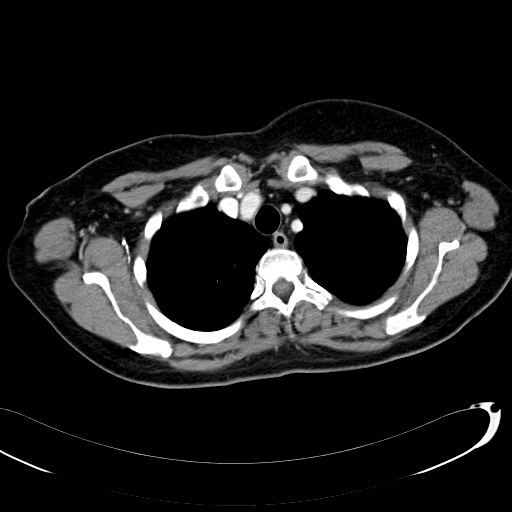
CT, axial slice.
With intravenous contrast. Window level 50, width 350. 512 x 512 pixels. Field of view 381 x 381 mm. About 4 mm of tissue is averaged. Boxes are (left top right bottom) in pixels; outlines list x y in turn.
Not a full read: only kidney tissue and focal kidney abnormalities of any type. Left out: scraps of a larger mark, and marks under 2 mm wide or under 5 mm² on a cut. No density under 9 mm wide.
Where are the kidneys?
The slice lies above the level of the kidneys, by roughly 24 cm; no kidney tissue is cut.
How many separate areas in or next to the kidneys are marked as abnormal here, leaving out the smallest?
None.